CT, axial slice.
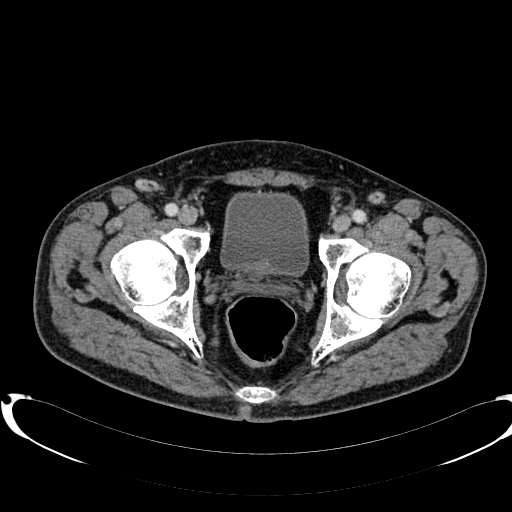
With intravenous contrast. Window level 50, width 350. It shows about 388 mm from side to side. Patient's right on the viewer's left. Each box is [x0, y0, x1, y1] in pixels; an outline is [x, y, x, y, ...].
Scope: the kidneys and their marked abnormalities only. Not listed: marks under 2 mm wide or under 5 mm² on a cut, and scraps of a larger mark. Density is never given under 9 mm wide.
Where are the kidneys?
The slice lies below the level of the kidneys, by about 15 cm; no kidney tissue is cut.
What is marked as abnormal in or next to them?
None.